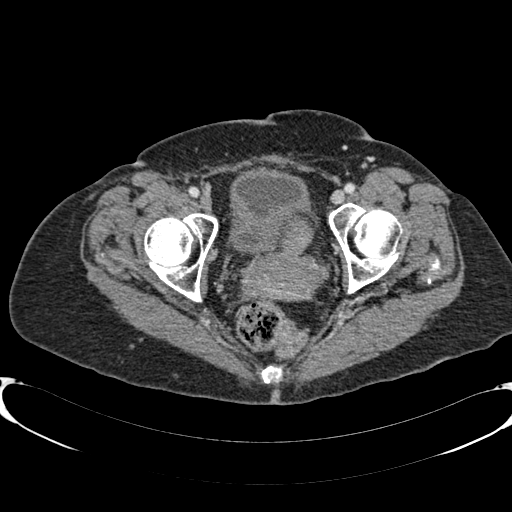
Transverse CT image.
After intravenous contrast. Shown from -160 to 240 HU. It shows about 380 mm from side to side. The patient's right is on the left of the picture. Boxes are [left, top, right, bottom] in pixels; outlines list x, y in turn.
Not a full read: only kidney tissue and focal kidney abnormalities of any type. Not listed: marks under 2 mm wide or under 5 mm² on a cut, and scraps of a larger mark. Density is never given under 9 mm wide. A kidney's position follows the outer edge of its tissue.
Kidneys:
The slice lies below the level of the kidneys, by about 15 cm; no kidney tissue is cut.